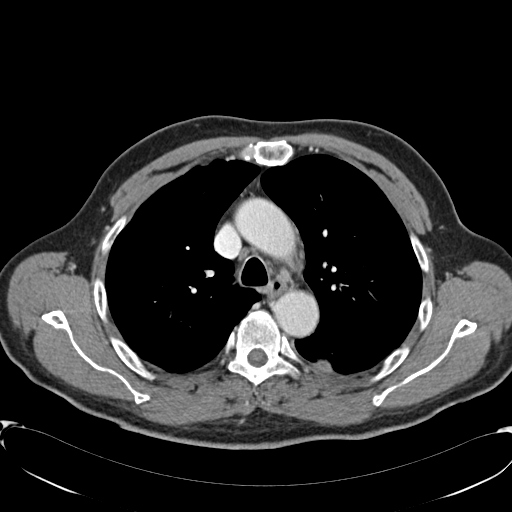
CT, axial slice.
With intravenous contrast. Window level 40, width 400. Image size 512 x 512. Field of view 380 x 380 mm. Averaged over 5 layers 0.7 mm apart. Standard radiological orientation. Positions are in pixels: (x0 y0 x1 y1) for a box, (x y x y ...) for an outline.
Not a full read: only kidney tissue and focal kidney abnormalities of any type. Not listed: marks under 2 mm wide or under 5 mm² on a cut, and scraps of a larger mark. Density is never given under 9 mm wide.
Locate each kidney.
This slice is about 18 cm above the level of the kidney and shows no kidney.
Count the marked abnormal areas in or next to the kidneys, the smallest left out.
None.